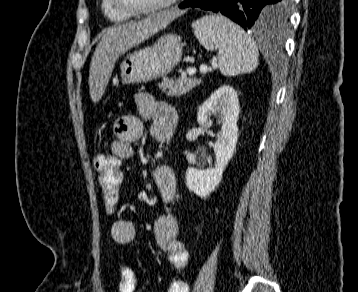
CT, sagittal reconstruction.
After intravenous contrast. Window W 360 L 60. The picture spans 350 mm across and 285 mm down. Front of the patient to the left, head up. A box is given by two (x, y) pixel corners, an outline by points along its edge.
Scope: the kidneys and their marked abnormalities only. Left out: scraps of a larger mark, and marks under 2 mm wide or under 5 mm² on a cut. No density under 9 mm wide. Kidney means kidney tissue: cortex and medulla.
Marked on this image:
Left kidney (184, 84)-(240, 199).
The left kidney shows no marked abnormality here.